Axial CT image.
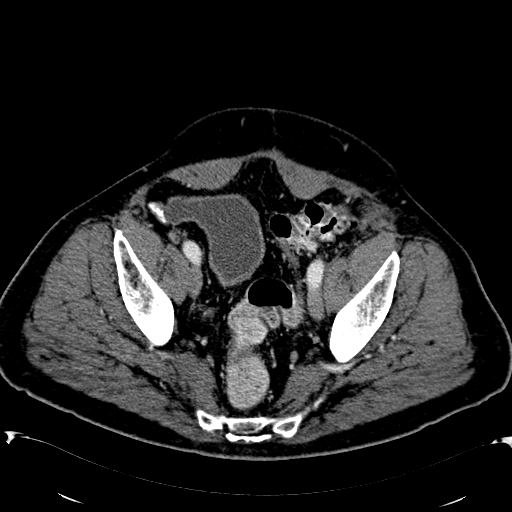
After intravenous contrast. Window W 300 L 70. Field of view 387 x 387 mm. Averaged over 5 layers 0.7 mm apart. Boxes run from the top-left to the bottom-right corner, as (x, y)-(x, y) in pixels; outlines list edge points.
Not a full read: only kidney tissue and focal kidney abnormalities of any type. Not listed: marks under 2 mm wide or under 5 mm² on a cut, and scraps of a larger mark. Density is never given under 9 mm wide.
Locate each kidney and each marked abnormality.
No kidney is on this slice, which lies about 13 cm below the level of the kidneys.